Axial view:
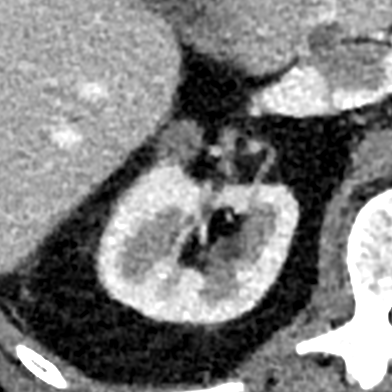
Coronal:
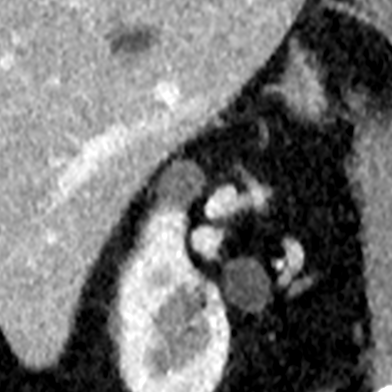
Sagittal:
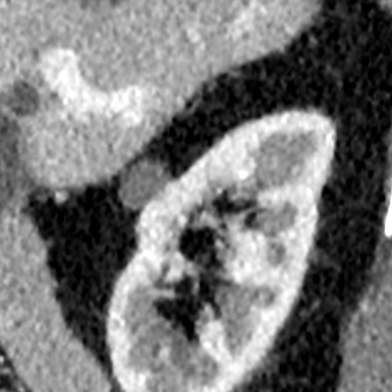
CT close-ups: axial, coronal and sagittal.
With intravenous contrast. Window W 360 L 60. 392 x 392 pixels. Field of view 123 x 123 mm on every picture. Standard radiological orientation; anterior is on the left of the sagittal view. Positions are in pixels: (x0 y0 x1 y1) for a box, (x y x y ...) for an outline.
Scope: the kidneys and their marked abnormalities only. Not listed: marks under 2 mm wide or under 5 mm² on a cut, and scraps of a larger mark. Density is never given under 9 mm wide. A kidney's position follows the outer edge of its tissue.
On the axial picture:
Right kidney tissue: (94 160 303 328).
| Finding and side | Description | Size on this cut | Attenuation | Position |
|---|---|---|---|---|
| abnormality, right kidney | anterior part | 17 mm | about 45 HU inside, hypodense to the adjacent parenchyma (185 HU) | (153 116 204 169) |
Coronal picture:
The right renal parenchyma is at (112 206 233 391) (partly outside the picture).
| Finding and side | Description | Size on this cut | Attenuation | Position |
|---|---|---|---|---|
| abnormality, right kidney | - | 18 mm | - | (153 160 205 213) |
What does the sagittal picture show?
Right kidney tissue: outline (292 107 316 110 329 120 334 129 334 146 331 154 331 166 324 179 324 185 319 198 316 231 311 239 311 258 306 272 301 279 299 295 260 370 244 381 234 391 124 391 116 379 112 357 108 350 108 307 112 302 119 278 125 273 128 265 134 259 139 249 141 213 157 203 164 193 166 186 177 181 222 136 230 133 233 129 244 123 258 120 268 114).
| Finding and side | Description | Size on this cut | Attenuation | Position |
|---|---|---|---|---|
| abnormality, right kidney | anterior part | 18 mm | - | (117 160 171 213) |
The abnormality at (153 116 204 169) (axial), (153 160 205 213) (coronal) and (117 160 171 213) (sagittal) is one and the same: right kidney, anterior middle third, 15 mm wide, 16 mm deep and 15 mm tall on these cuts.